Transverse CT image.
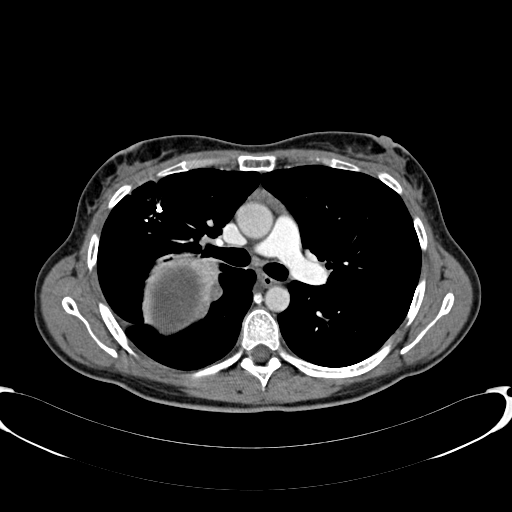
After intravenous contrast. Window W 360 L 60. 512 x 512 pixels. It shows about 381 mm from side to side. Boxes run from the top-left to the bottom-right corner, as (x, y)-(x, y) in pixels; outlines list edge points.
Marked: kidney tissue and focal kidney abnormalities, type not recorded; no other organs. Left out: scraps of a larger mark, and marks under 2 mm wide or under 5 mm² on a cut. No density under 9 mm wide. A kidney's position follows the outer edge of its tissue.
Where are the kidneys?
This slice is roughly 15 cm above the level of the kidneys and shows no kidney.
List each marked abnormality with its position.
None.